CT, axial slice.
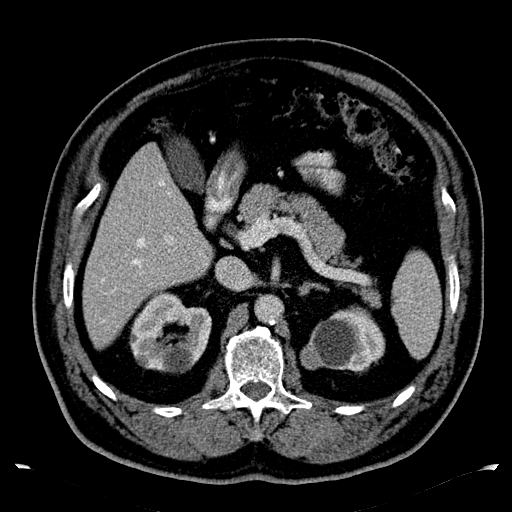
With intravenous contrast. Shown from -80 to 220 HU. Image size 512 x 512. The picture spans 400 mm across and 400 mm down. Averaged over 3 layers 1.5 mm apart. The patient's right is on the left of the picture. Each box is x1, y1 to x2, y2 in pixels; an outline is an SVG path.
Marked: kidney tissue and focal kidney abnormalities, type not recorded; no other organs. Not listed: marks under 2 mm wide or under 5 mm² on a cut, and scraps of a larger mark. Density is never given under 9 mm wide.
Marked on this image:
Right kidney tissue: outline M161 295H174L187 309L204 308L212 319L211 332L207 346L193 366L191 351L187 348L178 345L189 330L188 327L185 324L168 323L162 328L160 333V339L165 344H171L162 357V372L149 368L148 360L144 354H139L138 357L133 356L132 343L138 340V338L134 334H132L135 320L144 307L152 299Z. Left kidney tissue: outline M347 307H357L362 309L380 329L382 337L384 339L383 353L379 358L368 366L364 372H355L344 369L351 362L353 356L355 348V335L352 328L345 321L341 319L332 318Z; the slice crosses its upper third.
Focal abnormality of the right kidney, lateral part, 7 mm, at x1=129 y1=333 x2=139 y2=344. 13 mm focal abnormality of the right kidney, posterolateral part, at x1=135 y1=353 x2=150 y2=370; attenuation near 40 HU, darker than the nearby kidney tissue (about 90 HU). The right kidney has a focal abnormality of 26 mm, posterior part, at x1=161 y1=343 x2=193 y2=376; mean about 15 HU, darker than the nearby kidney tissue (about 75 HU). Focal abnormality of the left kidney, medial part, 48 mm, outline M328 319H342L352 327L355 334V349L351 363L342 368H332L325 366L319 369L308 370L302 364L300 360V354L306 346L313 344V338L318 325Z; mean about 15 HU, hypodense to the adjacent parenchyma (100 HU).